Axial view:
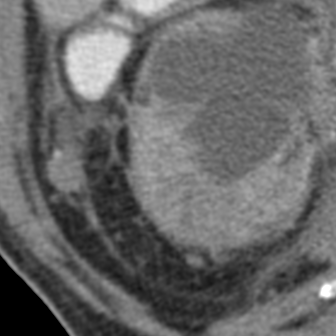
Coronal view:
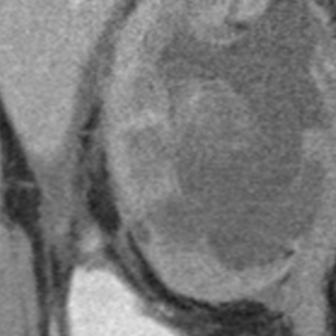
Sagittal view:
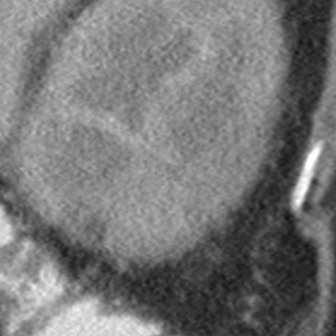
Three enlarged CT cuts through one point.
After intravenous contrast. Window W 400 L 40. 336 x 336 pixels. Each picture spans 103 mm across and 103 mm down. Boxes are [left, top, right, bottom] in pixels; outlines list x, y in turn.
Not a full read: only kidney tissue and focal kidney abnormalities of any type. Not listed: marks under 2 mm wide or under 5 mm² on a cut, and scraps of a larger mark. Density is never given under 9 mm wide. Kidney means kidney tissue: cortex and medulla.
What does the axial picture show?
Right kidney tissue: outline [201, 8, 229, 10, 230, 16, 227, 23, 218, 33, 215, 40, 216, 52, 207, 56, 193, 52, 190, 44, 172, 46, 169, 50, 157, 54, 151, 64, 154, 75, 154, 90, 160, 98, 170, 103, 172, 109, 169, 114, 173, 118, 179, 119, 184, 125, 184, 134, 198, 150, 201, 163, 219, 180, 226, 180, 242, 175, 246, 169, 253, 167, 258, 160, 270, 154, 276, 147, 281, 146, 285, 140, 294, 134, 304, 135, 309, 140, 312, 148, 309, 191, 299, 211, 291, 219, 284, 221, 272, 230, 267, 236, 239, 246, 194, 244, 175, 236, 157, 220, 144, 202, 137, 188, 133, 169, 133, 136, 131, 132, 133, 105, 144, 106, 149, 100, 147, 95, 135, 94, 138, 72, 149, 58, 155, 35, 163, 27, 169, 25, 174, 18, 189, 15, 193, 10].
Right renal focal lesion, at [133, 93, 151, 108]; smaller than 5 mm in this plane.
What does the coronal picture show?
Right kidney tissue: outline [140, 0, 235, 0, 225, 29, 212, 50, 200, 62, 194, 67, 176, 70, 165, 75, 134, 77, 130, 82, 128, 97, 137, 106, 157, 110, 172, 116, 179, 127, 179, 136, 188, 144, 187, 149, 169, 154, 162, 160, 172, 170, 173, 182, 150, 215, 153, 222, 170, 238, 179, 240, 197, 249, 224, 263, 230, 269, 244, 270, 261, 263, 294, 258, 294, 265, 282, 273, 280, 281, 272, 292, 267, 295, 244, 299, 201, 300, 173, 291, 163, 283, 144, 252, 144, 245, 148, 241, 148, 234, 139, 225, 136, 229, 131, 229, 121, 217, 121, 203, 116, 191, 113, 167, 103, 135, 104, 82, 117, 28] (cut off by the picture's edge).
4.1 x 2.4 cm focal lesion of the right kidney, outline [135, 76, 183, 76, 193, 79, 203, 79, 240, 96, 247, 102, 255, 115, 254, 128, 248, 146, 236, 158, 220, 161, 201, 161, 191, 158, 189, 154, 194, 142, 194, 138, 191, 134, 184, 131, 171, 116, 155, 110, 135, 106, 129, 101, 130, 80]. 0.8 x 0.4 cm focal lesion of the right kidney, at [131, 221, 152, 246]. Right renal focal lesion, outline [324, 131, 335, 131, 335, 132, 335, 150, 334, 151, 324, 151, 314, 149, 302, 142, 302, 139, 308, 135]; cut off by the picture's edge. Right renal focal lesion, outline [332, 67, 335, 67, 335, 95, 326, 90, 316, 80, 316, 76, 320, 72]; cut off by the picture's edge.
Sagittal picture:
Right kidney tissue: outline [98, 0, 264, 0, 288, 17, 276, 28, 283, 64, 282, 75, 284, 83, 272, 99, 268, 112, 272, 124, 272, 133, 254, 149, 251, 167, 234, 192, 235, 203, 221, 211, 195, 238, 175, 243, 158, 254, 119, 254, 110, 251, 104, 245, 106, 228, 103, 224, 91, 241, 77, 240, 70, 237, 61, 226, 44, 220, 30, 208, 16, 181, 14, 147, 19, 137, 20, 125, 41, 87, 44, 76, 49, 70, 68, 28, 78, 15] (partly outside the picture).
Focal lesion of the right kidney, posterior part, 5.3 x 3.4 cm, outline [223, 43, 237, 45, 237, 50, 225, 73, 213, 76, 182, 77, 180, 79, 182, 81, 193, 85, 222, 88, 238, 92, 248, 99, 248, 117, 231, 133, 223, 144, 217, 147, 207, 150, 166, 149, 157, 143, 156, 138, 152, 134, 129, 128, 111, 112, 81, 102, 78, 99, 83, 84, 90, 77, 121, 72, 143, 72, 179, 67, 204, 57, 214, 45]. 0.7 x 0.4 cm focal lesion of the right kidney, anterior part, at [92, 221, 109, 246].
Axial [133, 93, 151, 108], coronal [131, 221, 152, 246] and sagittal [92, 221, 109, 246] show the same focal lesion: right kidney.